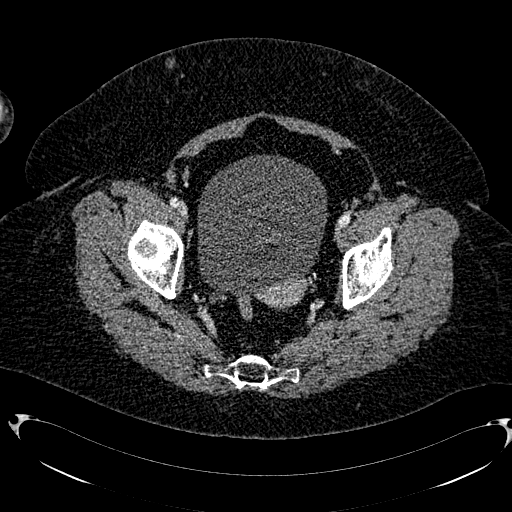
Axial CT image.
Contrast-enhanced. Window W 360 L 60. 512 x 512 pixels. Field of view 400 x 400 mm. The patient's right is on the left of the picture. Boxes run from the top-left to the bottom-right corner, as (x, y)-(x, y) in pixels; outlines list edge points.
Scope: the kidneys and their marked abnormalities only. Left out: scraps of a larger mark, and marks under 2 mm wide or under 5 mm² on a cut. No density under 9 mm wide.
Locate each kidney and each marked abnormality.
This slice is roughly 10 cm below the level of the kidneys and shows no kidney.